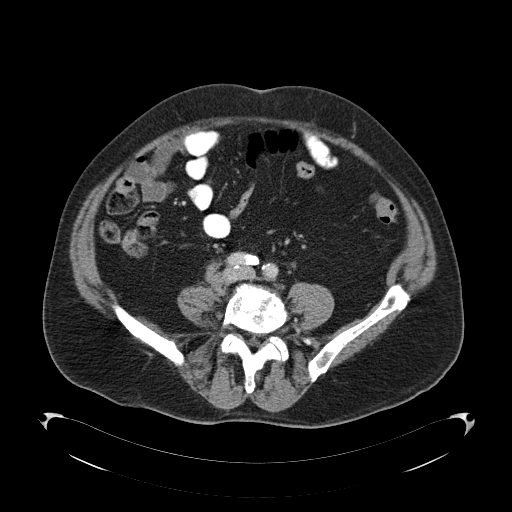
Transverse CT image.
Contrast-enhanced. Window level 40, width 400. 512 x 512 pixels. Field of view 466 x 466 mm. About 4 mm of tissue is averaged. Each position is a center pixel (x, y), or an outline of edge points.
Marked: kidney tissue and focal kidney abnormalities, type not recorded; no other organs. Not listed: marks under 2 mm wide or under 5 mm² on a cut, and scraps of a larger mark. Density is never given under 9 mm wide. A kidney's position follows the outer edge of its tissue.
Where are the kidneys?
This slice is roughly 6 cm below the level of the kidneys and shows no kidney.
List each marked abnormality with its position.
None.